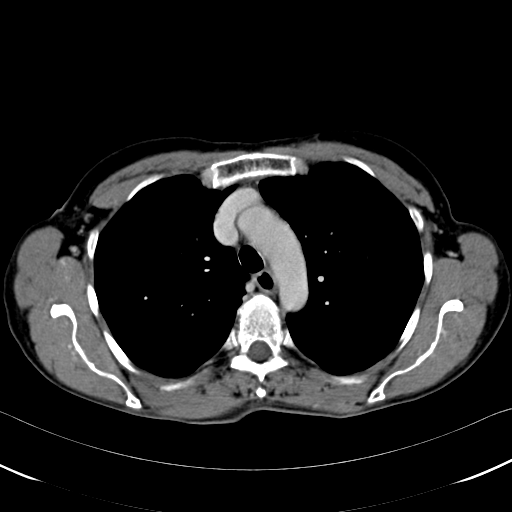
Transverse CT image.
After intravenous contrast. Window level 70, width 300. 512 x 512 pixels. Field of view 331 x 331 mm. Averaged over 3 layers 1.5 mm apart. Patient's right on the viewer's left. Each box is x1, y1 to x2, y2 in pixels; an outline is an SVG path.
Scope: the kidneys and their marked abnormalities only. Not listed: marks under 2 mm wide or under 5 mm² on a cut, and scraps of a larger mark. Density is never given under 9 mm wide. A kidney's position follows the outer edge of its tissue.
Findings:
This slice is about 18 cm above the level of the kidneys and shows no kidney.